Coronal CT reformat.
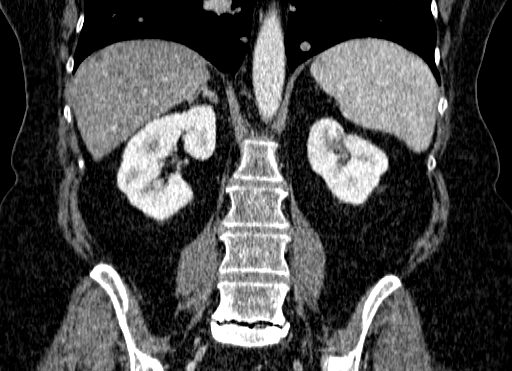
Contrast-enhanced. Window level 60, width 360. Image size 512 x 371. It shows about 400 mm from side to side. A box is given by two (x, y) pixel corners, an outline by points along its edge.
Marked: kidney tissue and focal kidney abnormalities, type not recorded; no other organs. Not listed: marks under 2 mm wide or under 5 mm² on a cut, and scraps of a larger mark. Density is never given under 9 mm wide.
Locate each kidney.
The right renal parenchyma is at (115, 106)-(218, 223). Left kidney tissue: (306, 117)-(390, 207).
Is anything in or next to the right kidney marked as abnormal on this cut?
No. No focal abnormality is marked in the right kidney on this image.
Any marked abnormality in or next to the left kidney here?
No. The left kidney shows no marked abnormality here.